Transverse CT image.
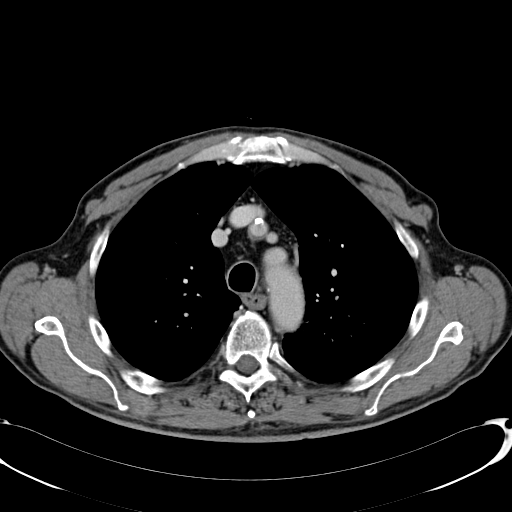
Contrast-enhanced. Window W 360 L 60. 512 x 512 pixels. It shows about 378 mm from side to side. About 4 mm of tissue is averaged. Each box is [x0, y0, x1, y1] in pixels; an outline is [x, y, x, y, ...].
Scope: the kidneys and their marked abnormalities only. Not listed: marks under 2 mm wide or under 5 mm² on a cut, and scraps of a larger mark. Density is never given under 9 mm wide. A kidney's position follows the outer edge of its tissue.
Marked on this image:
The slice lies above the level of the kidneys, by about 24 cm; no kidney tissue is cut.